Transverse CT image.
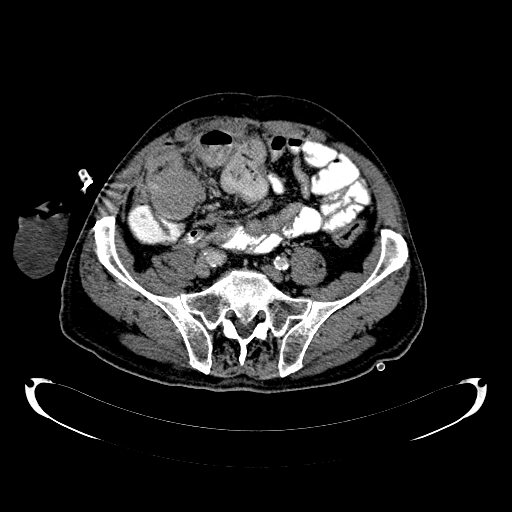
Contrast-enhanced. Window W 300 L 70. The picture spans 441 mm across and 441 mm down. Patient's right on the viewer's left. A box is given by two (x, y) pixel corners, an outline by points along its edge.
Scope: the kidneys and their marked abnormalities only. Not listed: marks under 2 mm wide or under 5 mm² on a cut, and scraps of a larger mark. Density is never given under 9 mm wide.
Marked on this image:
This slice is about 3 cm below the level of the kidneys and shows no kidney.